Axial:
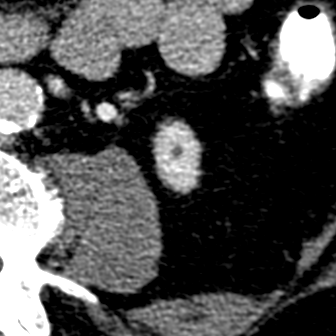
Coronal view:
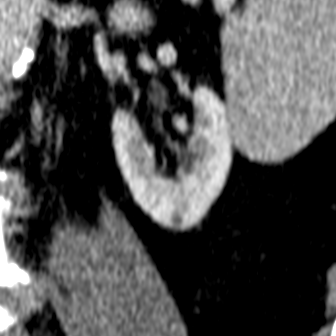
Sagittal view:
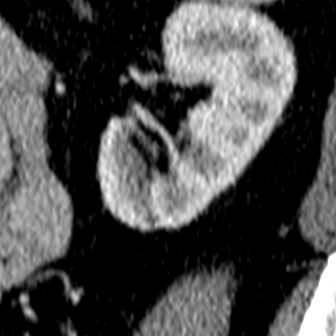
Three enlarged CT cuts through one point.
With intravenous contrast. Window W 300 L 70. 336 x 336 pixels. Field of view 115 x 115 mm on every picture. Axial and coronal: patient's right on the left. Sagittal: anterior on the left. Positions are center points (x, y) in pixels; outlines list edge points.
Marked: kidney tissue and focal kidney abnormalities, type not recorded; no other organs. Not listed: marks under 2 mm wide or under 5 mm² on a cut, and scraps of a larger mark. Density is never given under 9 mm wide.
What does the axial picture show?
Left kidney tissue: outline (170, 118) (183, 120) (196, 133) (198, 142) (202, 144) (202, 176) (198, 178) (196, 188) (190, 190) (173, 188) (157, 170) (157, 161) (155, 159) (155, 137) (157, 134) (157, 127) (160, 126) (164, 120); the slice crosses its lower pole.
The left kidney has a focal abnormality of 5 x 4 mm, at center (178, 152).
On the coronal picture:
Left kidney tissue: in two parts, center (129, 17) and outline (201, 83) (206, 83) (213, 90) (230, 124) (232, 150) (231, 169) (219, 199) (214, 203) (202, 221) (196, 227) (187, 231) (180, 231) (179, 227) (183, 224) (184, 221) (178, 218) (173, 221) (175, 227) (171, 230) (166, 227) (159, 227) (155, 221) (139, 207) (129, 192) (128, 186) (122, 177) (121, 170) (116, 163) (111, 122) (121, 114) (130, 114) (149, 141) (154, 151) (155, 163) (158, 169) (166, 175) (177, 174) (190, 142) (193, 128) (192, 102) (195, 92).
Left renal focal abnormality, at center (178, 222); smaller than 5 mm in this plane.
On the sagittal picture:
Left kidney tissue: outline (199, 1) (217, 3) (248, 12) (276, 26) (285, 44) (292, 52) (295, 61) (292, 92) (288, 98) (286, 108) (275, 127) (234, 183) (225, 191) (219, 193) (205, 209) (195, 218) (191, 219) (185, 226) (176, 228) (172, 231) (137, 231) (132, 227) (126, 227) (114, 218) (104, 204) (98, 177) (101, 141) (108, 125) (118, 118) (123, 118) (133, 126) (134, 146) (139, 150) (139, 153) (150, 172) (157, 175) (163, 175) (170, 171) (173, 154) (186, 146) (188, 123) (206, 102) (204, 98) (211, 93) (210, 90) (201, 84) (188, 83) (167, 69) (164, 56) (165, 30) (170, 20) (181, 7).
Left renal focal abnormality, at center (152, 222); under 5 mm on this cut.
The focal abnormality at center (178, 152) (axial), center (178, 222) (coronal) and center (152, 222) (sagittal) is one and the same: left kidney, lower pole, 4 x 4 x 3 mm (transverse x AP x craniocaudal).